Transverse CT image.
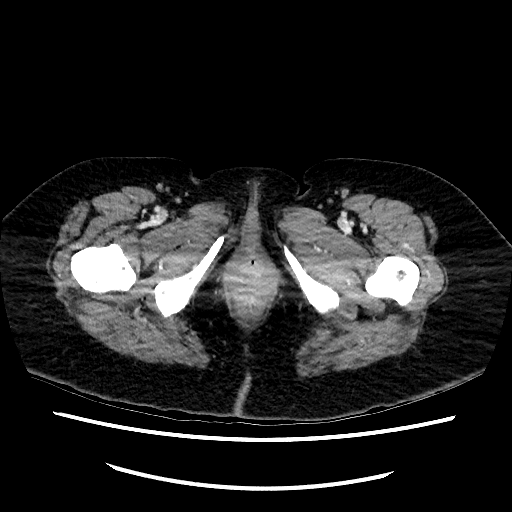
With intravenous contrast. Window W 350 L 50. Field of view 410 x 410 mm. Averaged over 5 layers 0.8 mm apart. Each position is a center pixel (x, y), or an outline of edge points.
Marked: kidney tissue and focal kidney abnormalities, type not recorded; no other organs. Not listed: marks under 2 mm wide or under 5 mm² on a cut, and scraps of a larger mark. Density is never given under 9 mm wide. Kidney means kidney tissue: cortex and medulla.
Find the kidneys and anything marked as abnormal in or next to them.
No kidney is on this slice, which lies roughly 18 cm below the level of the kidneys.